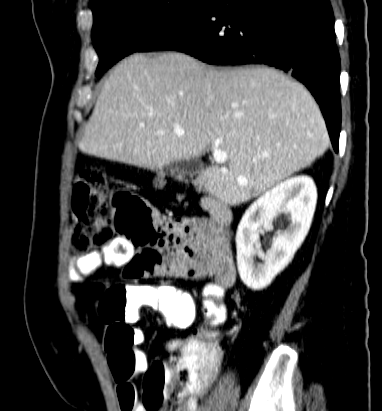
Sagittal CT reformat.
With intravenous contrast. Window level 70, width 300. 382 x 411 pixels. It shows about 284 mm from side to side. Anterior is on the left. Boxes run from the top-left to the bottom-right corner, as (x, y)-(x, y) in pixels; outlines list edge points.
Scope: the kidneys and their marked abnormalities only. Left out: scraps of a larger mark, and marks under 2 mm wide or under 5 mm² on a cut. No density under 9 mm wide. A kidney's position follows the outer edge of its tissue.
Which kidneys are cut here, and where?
Right kidney tissue: outline (297, 175) (308, 176) (315, 183) (318, 194) (315, 215) (312, 219) (311, 225) (303, 243) (297, 250) (289, 264) (267, 288) (260, 291) (254, 291) (245, 285) (241, 279) (238, 270) (236, 256) (236, 236) (238, 226) (242, 219) (242, 216) (248, 208) (265, 192) (284, 180).
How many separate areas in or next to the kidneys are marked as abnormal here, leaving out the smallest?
None.
No abnormality is recorded in the right kidney on this cut.